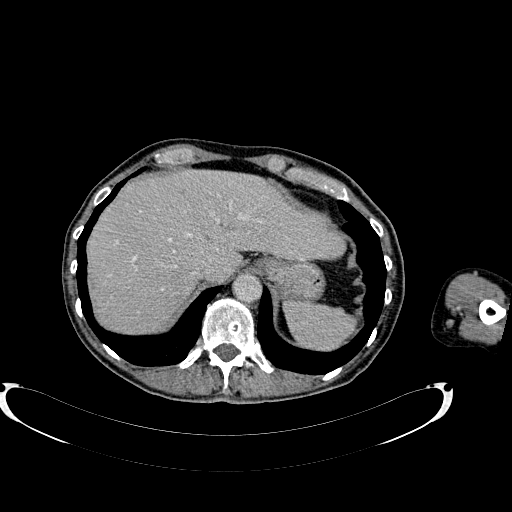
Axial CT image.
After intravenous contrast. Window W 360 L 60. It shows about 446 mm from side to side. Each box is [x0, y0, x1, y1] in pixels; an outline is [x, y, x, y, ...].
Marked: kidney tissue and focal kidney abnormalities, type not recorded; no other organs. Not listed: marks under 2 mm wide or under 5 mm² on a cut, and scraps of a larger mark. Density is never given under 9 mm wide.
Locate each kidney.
This slice is less than 3 cm above the level of the kidneys and shows no kidney.
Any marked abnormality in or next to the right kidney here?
No.
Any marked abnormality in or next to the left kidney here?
No.